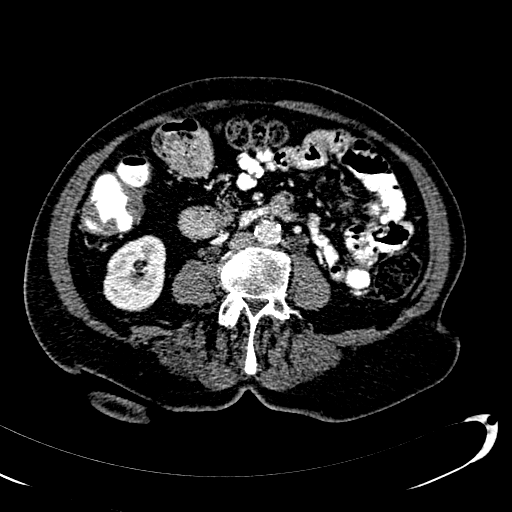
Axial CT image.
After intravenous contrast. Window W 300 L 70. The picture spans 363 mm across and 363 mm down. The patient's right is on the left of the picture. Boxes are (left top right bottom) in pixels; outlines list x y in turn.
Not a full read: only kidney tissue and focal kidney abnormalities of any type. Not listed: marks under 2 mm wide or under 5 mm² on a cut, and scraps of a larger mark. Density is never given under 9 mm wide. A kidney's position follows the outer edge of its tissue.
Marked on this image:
Right kidney tissue: outline (145 236 158 238 164 244 166 252 164 268 164 286 162 287 162 291 159 294 158 299 155 301 154 305 149 307 148 309 143 310 142 312 130 312 129 310 120 309 119 307 114 306 107 299 106 294 104 293 104 281 106 280 107 268 109 267 109 262 113 255 124 245); the slice crosses its lower pole. The left kidney is not seen on this cut.
No focal abnormality is marked in the right kidney on this image.